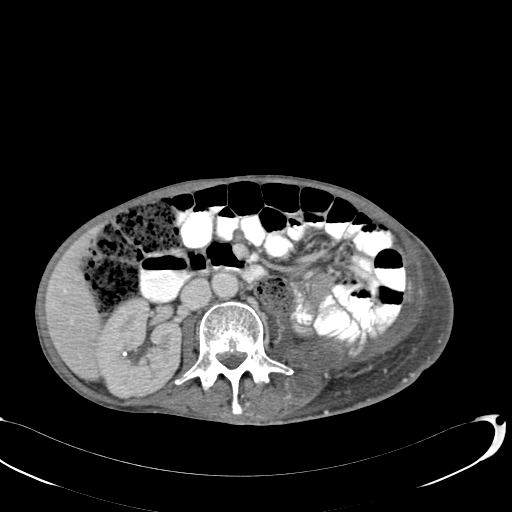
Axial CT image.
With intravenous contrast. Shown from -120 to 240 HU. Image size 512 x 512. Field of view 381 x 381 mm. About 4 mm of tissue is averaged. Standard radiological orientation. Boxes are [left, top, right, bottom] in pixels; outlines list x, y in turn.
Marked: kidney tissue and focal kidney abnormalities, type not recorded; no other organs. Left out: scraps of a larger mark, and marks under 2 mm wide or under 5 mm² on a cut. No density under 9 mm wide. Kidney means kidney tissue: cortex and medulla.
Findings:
Right kidney tissue: outline [132, 300, 143, 300, 147, 302, 149, 304, 149, 316, 146, 320, 145, 325, 144, 343, 141, 346, 139, 346, 136, 350, 130, 351, 128, 353, 125, 352, 123, 354, 123, 356, 128, 360, 131, 360, 134, 366, 137, 366, 141, 358, 146, 355, 148, 349, 152, 346, 152, 332, 156, 327, 165, 323, 174, 323, 180, 328, 181, 354, 177, 369, 171, 378, 161, 388, 155, 392, 149, 393, 144, 396, 122, 398, 114, 395, 108, 388, 107, 383, 99, 367, 97, 347, 100, 335, 111, 317, 123, 305]. The left renal fossa holds no kidney.
No focal abnormality is recorded in the right kidney on this cut.